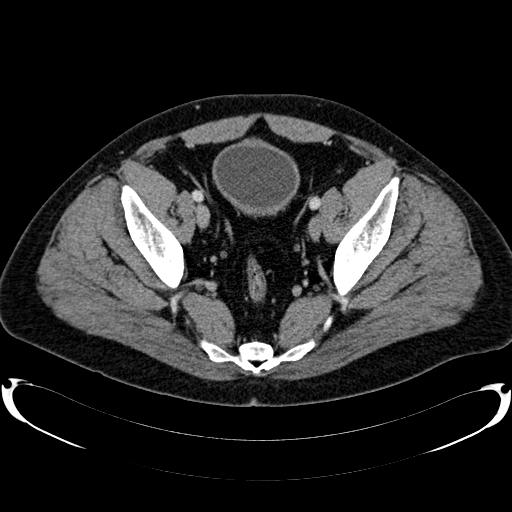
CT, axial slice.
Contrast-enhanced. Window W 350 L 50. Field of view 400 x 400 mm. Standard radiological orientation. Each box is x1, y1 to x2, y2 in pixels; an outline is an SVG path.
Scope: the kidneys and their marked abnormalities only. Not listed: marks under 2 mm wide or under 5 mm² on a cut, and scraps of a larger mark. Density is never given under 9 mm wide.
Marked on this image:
No kidney is on this slice, which lies about 14 cm below the level of the kidneys.